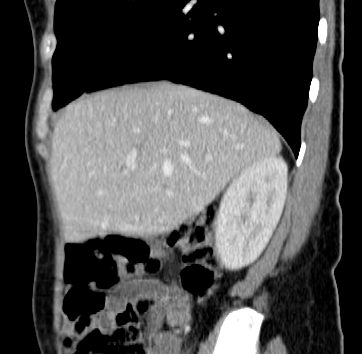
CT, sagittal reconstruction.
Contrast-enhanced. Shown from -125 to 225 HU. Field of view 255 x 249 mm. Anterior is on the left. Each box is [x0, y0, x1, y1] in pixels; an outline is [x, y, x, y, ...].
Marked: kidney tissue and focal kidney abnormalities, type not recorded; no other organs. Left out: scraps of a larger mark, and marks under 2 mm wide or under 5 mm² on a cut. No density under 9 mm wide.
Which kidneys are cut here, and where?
Right kidney tissue: outline [267, 159, 281, 159, 287, 164, 288, 183, 284, 207, 280, 213, 280, 217, 269, 238, 269, 241, 259, 255, 259, 257, 249, 265, 240, 269, 229, 269, 221, 264, 215, 248, 217, 230, 216, 220, 222, 197, 233, 180, 240, 175, 247, 167].
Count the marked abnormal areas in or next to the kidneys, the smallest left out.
None.
No focal lesion is recorded in the right kidney on this cut.